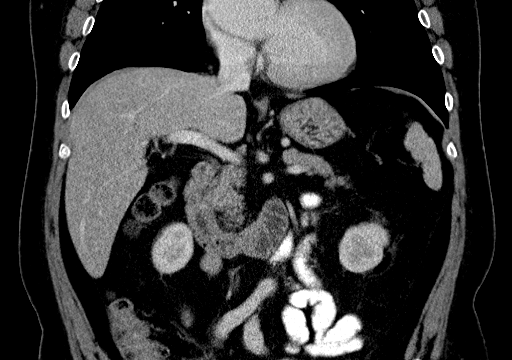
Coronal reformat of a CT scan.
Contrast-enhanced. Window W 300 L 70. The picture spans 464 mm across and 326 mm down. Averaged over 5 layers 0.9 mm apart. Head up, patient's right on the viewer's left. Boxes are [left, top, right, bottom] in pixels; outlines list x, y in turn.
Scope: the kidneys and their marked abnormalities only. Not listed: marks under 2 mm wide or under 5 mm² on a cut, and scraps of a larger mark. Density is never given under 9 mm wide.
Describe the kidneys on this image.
Right kidney tissue: outline [173, 223, 183, 223, 190, 227, 193, 234, 195, 246, 189, 261, 181, 269, 174, 273, 161, 273, 153, 264, 153, 248, 157, 237, 169, 225]. Left kidney tissue: outline [373, 221, 379, 221, 384, 224, 384, 228, 387, 231, 389, 241, 383, 249, 384, 256, 382, 261, 372, 269, 363, 273, 356, 273, 347, 270, 340, 261, 338, 248, 340, 241, 345, 235, 345, 233, 353, 226].
No focal abnormality is marked in either kidney on this image.